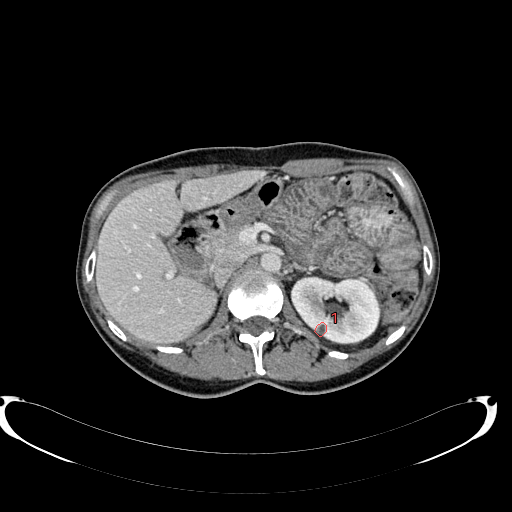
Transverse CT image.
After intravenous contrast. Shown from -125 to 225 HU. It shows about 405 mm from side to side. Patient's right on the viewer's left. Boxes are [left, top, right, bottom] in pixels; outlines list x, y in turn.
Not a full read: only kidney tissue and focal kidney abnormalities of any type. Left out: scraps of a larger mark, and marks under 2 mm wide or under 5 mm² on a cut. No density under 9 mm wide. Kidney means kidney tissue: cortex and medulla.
The right renal fossa holds no kidney. The left renal parenchyma is at [289, 275, 381, 345].
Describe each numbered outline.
1. The left kidney has an abnormality of 0.9 x 0.6 cm, posteromedial part.